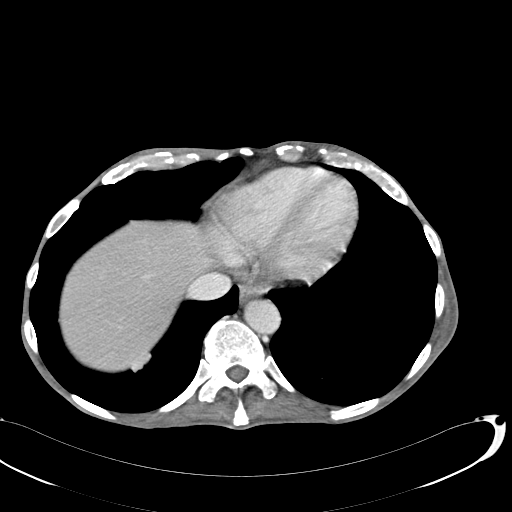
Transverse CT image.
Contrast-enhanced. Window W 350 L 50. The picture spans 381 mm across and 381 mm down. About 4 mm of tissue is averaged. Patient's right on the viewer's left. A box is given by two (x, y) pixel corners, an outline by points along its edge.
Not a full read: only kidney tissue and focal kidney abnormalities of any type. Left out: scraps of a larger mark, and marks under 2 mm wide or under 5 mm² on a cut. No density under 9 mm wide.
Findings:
The slice lies above the level of the kidney, by about 10 cm; no kidney tissue is cut.